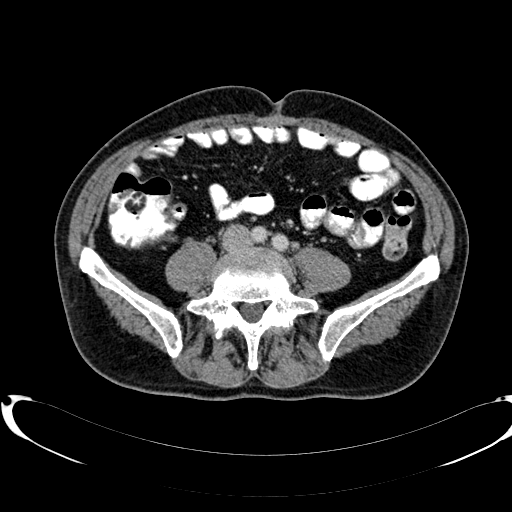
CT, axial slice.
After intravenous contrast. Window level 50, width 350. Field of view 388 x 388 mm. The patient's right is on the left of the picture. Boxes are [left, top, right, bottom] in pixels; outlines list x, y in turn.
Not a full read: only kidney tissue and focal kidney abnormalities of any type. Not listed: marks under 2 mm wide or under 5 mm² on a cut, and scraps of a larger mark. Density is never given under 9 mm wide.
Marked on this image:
The slice lies below the level of the kidneys, by less than 3 cm; no kidney tissue is cut.